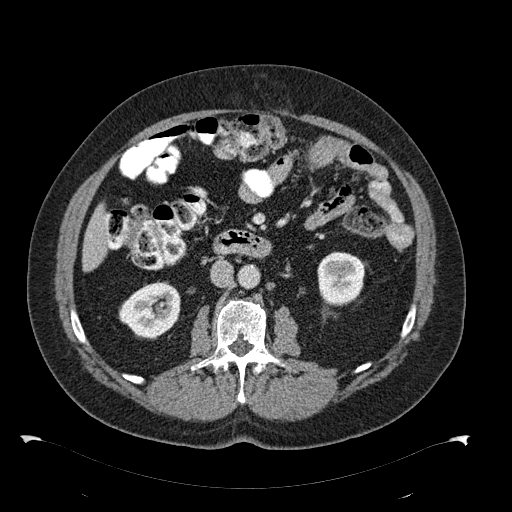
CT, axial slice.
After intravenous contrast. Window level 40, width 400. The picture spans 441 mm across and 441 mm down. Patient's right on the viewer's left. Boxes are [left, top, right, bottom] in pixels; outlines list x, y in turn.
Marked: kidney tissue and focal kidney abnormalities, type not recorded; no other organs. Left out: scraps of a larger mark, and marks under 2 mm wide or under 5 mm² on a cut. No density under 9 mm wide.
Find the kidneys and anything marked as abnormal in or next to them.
Right kidney tissue: [119, 281, 182, 340]; the slice crosses its lower pole. Left kidney tissue: [316, 250, 367, 306], cut through its lower pole.
No focal abnormality is recorded in either kidney on this cut.